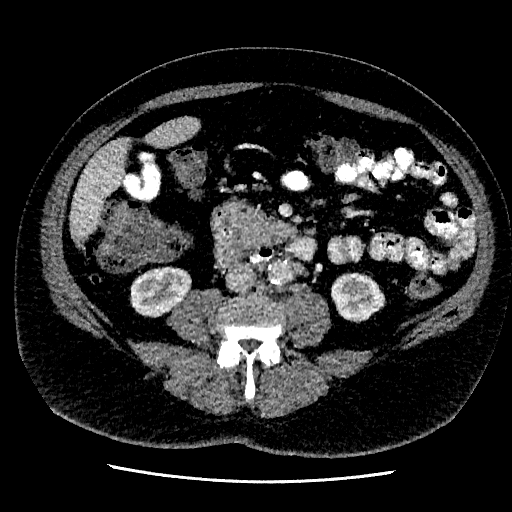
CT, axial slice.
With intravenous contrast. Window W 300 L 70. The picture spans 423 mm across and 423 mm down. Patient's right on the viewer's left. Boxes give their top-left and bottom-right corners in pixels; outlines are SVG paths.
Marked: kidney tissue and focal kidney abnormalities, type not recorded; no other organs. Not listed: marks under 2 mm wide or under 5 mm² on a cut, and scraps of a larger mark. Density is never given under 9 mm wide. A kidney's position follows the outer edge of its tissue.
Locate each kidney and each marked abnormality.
Right kidney tissue: outline M163 268L180 269L188 276L190 275V288L183 295L180 302L164 314L157 316L143 315L135 309L132 302V290L135 283L142 275L147 272Z; the slice crosses its lower pole. Left kidney tissue: outline M347 274H359L372 278L374 281L378 283L382 292L385 294V306L380 311L375 313L367 321L352 322L346 320L340 315L339 311L336 309V306L332 298V287L339 277Z, at the level of its lower pole.
No lesion is recorded in either kidney on this cut.